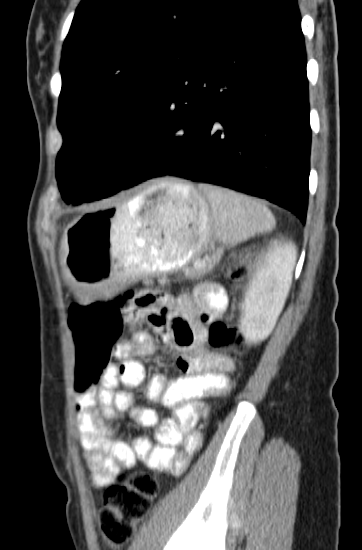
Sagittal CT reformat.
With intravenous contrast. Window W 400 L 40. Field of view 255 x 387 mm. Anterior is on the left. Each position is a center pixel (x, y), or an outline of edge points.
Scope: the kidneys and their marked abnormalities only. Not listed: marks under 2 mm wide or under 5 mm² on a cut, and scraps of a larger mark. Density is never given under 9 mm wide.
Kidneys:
Left kidney tissue: outline (283, 241) (291, 243) (296, 249) (296, 262) (293, 268) (290, 290) (284, 308) (274, 330) (267, 339) (257, 344) (246, 344) (245, 340) (238, 330) (241, 302) (245, 286) (254, 269) (264, 259) (266, 251) (277, 243) (281, 243).
The left kidney shows no marked focal abnormality here.